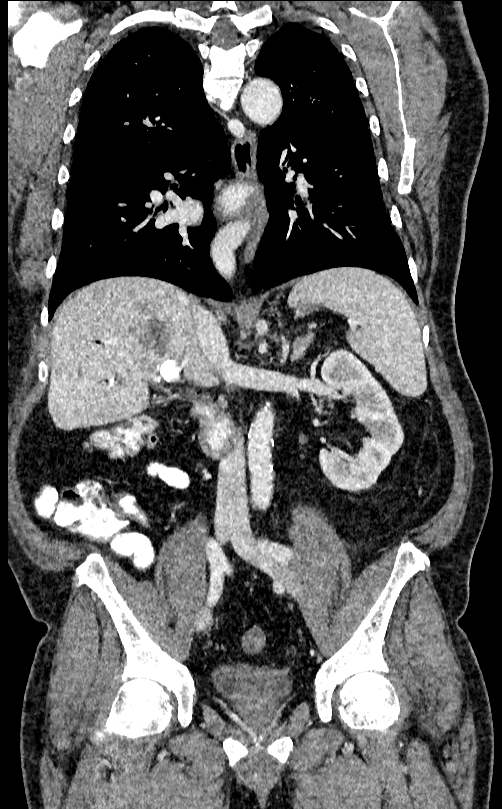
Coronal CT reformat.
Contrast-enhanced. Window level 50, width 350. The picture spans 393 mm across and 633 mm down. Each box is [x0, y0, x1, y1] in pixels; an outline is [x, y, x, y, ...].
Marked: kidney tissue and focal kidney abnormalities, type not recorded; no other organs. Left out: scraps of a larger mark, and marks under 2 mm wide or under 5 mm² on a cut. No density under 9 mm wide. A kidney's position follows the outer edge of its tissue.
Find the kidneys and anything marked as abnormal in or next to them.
The right kidney is not seen on this cut. Left kidney tissue: outline [339, 351, 352, 354, 365, 366, 373, 378, 380, 385, 388, 396, 388, 401, 391, 405, 403, 434, 403, 441, 399, 448, 391, 456, 389, 463, 385, 466, 379, 477, 370, 486, 359, 490, 344, 488, 334, 482, 327, 475, 321, 464, 320, 457, 321, 451, 323, 449, 332, 449, 334, 452, 346, 453, 350, 456, 352, 456, 365, 447, 365, 443, 363, 438, 367, 438, 371, 435, 366, 427, 353, 415, 353, 410, 357, 403, 355, 398, 352, 395, 346, 396, 339, 388, 337, 390, 332, 389, 323, 379, 322, 369, 324, 362, 333, 353].
The left kidney shows no marked lesion here.